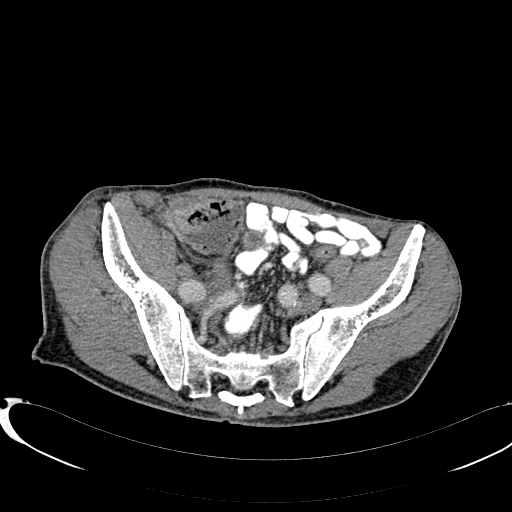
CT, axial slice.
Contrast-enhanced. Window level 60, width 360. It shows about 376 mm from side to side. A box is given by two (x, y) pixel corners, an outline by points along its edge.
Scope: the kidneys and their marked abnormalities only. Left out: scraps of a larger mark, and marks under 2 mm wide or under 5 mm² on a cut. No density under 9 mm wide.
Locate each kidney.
This slice is about 12 cm below the level of the kidneys and shows no kidney.
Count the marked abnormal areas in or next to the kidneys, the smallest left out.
None.